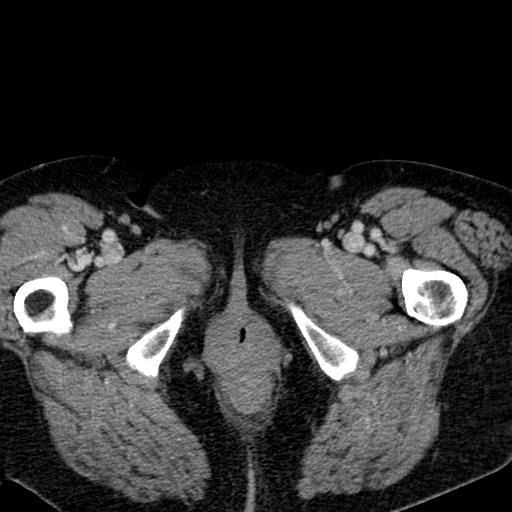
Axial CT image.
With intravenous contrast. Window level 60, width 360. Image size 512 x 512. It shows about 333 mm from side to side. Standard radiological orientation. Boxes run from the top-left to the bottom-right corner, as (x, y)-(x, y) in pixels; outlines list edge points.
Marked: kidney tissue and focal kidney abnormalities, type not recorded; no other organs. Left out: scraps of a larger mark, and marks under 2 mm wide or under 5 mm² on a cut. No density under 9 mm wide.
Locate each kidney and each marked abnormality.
The slice lies below the level of the kidneys, by about 21 cm; no kidney tissue is cut.